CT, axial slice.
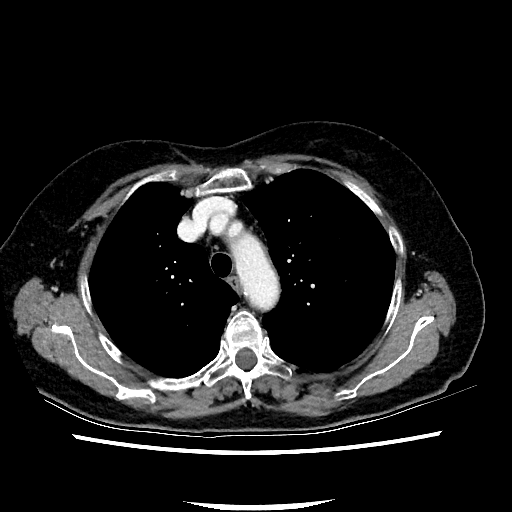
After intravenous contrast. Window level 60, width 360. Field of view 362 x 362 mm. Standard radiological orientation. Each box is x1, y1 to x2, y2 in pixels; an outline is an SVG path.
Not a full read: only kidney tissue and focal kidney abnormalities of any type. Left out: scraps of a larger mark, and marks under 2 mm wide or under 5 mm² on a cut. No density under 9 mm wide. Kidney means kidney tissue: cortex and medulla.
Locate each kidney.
The slice lies above the level of the kidneys, by roughly 20 cm; no kidney tissue is cut.
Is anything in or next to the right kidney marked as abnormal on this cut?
No.
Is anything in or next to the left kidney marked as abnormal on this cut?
No.